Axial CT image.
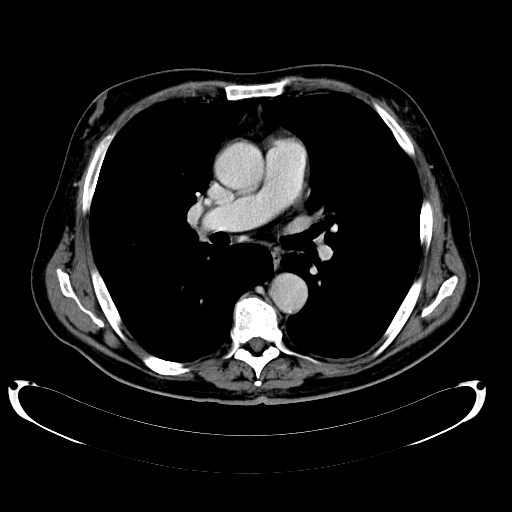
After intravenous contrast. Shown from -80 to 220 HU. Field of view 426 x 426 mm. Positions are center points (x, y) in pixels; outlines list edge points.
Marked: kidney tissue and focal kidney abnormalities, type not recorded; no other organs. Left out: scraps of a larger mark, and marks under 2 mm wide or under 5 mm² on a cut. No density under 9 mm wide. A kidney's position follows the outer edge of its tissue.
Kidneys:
This slice is about 13 cm above the level of the kidneys and shows no kidney.